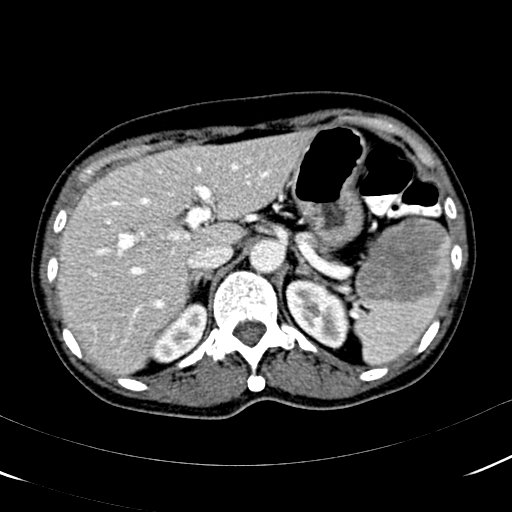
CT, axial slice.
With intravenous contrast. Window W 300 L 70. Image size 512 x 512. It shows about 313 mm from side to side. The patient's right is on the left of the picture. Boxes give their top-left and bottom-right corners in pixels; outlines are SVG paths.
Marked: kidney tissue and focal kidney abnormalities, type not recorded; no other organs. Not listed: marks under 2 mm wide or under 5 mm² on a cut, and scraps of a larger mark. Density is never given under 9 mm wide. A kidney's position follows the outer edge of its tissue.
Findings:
Right kidney x1=150 y1=303 x2=209 y2=365, at the level of its upper pole. Left kidney tissue: x1=284 y1=278 x2=352 y2=350, cut through its upper pole.
No focal abnormality is marked in either kidney on this image.